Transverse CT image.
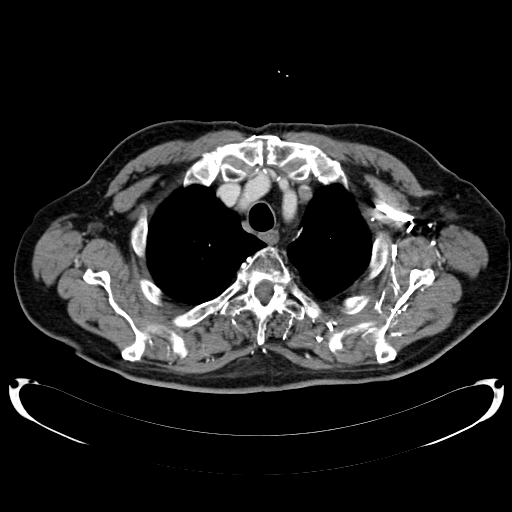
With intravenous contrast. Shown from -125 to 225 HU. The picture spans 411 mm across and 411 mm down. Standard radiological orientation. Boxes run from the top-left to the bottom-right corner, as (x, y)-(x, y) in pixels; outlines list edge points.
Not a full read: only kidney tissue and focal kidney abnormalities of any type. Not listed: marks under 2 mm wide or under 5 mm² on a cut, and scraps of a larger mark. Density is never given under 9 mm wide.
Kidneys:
This slice is roughly 23 cm above the level of the kidneys and shows no kidney.